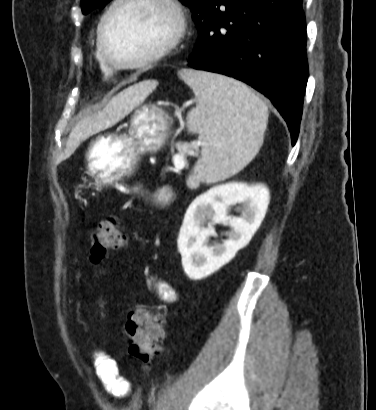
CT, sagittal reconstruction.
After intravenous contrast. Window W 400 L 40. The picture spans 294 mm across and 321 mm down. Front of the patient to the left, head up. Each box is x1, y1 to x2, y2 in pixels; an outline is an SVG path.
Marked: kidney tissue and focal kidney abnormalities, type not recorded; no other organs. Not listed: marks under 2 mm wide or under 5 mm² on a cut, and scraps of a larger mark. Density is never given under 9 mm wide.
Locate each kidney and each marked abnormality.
Left kidney x1=177 y1=180 x2=272 y2=281.
The left kidney shows no marked lesion here.